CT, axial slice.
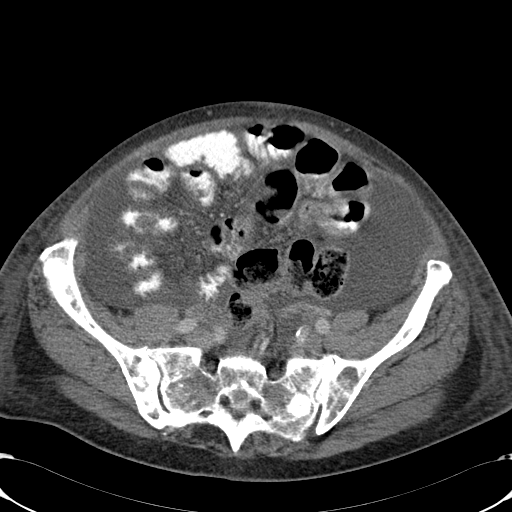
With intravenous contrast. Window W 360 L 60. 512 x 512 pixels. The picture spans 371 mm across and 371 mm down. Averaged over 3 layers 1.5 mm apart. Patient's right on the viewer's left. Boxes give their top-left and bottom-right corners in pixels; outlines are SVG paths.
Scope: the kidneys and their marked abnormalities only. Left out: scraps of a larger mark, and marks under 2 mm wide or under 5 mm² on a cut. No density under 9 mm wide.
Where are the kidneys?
No kidney is on this slice, which lies roughly 7 cm below the level of the kidneys.
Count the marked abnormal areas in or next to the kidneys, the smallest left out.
None.